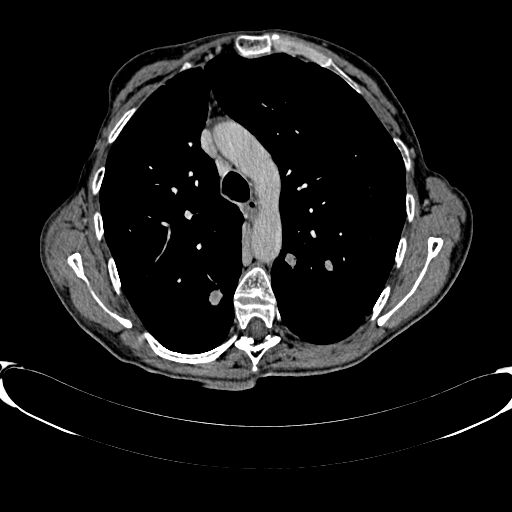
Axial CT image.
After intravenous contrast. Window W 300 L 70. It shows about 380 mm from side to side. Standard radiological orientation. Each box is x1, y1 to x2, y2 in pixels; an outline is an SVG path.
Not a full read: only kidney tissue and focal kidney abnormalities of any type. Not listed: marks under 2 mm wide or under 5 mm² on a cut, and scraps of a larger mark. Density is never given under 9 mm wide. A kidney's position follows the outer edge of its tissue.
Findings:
No kidney is on this slice, which lies about 15 cm above the level of the kidneys.